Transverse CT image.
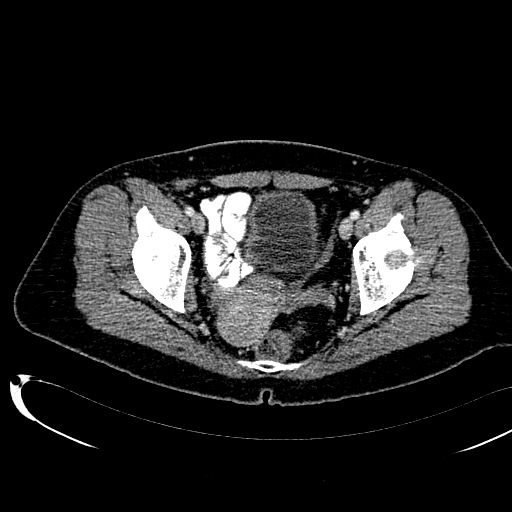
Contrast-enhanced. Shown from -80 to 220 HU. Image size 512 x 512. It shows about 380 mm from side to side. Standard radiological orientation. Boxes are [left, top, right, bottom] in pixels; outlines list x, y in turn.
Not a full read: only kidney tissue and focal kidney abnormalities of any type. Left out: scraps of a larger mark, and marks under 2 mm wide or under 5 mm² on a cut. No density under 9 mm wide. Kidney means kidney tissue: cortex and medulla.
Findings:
No kidney is on this slice, which lies roughly 14 cm below the level of the kidneys.